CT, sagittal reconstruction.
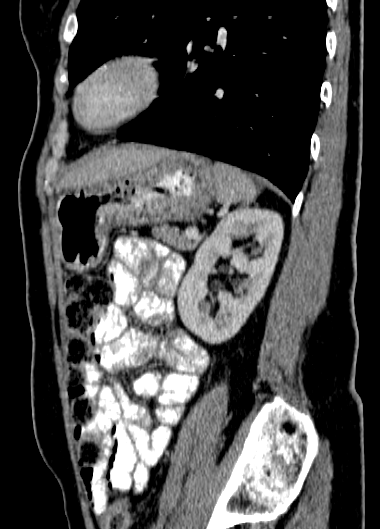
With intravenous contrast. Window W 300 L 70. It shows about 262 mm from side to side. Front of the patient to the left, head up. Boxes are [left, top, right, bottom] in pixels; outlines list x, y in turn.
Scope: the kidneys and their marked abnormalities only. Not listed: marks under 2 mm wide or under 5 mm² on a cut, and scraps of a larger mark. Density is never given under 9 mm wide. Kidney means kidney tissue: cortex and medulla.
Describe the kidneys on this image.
The left renal parenchyma is at [176, 207, 285, 346].
The left kidney shows no marked focal lesion here.